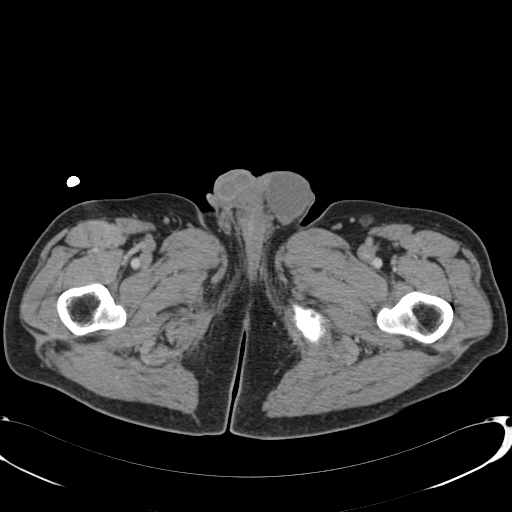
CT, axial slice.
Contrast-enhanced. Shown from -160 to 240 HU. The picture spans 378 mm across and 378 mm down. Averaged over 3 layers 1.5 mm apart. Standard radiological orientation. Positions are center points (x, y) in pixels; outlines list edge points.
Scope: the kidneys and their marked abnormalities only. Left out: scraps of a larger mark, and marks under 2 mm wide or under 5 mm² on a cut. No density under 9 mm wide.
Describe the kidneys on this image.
No kidney is on this slice, which lies roughly 22 cm below the level of the kidneys.